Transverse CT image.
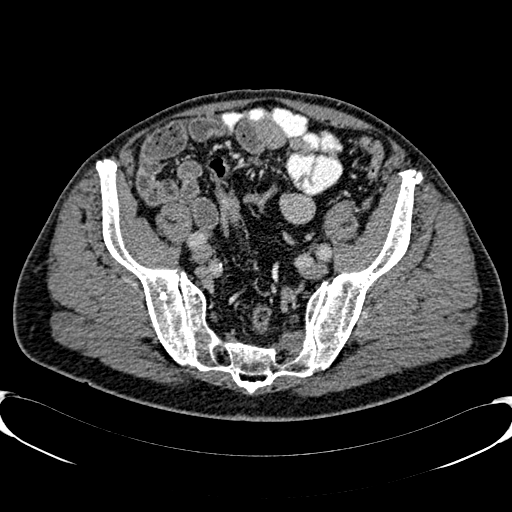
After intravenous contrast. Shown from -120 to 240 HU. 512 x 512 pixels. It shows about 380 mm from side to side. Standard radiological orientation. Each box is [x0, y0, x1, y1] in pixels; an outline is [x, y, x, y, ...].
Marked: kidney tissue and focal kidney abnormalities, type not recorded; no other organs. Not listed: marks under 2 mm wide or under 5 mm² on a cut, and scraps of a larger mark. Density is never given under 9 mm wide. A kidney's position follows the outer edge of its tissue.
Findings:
The slice lies below the level of the kidneys, by roughly 9 cm; no kidney tissue is cut.